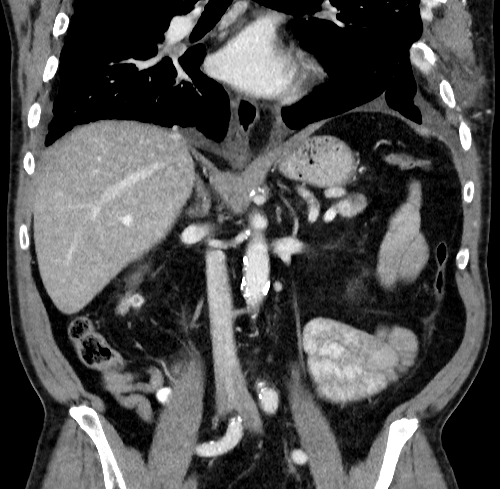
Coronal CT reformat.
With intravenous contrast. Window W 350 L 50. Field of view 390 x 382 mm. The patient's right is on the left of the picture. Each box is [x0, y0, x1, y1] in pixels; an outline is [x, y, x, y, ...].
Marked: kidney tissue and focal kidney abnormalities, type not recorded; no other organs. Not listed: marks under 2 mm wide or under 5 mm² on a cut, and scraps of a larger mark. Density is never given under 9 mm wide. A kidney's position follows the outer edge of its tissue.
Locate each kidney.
The right renal parenchyma is at [116, 294, 144, 315]. No left kidney on this image.
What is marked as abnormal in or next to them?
None to list on this cut.